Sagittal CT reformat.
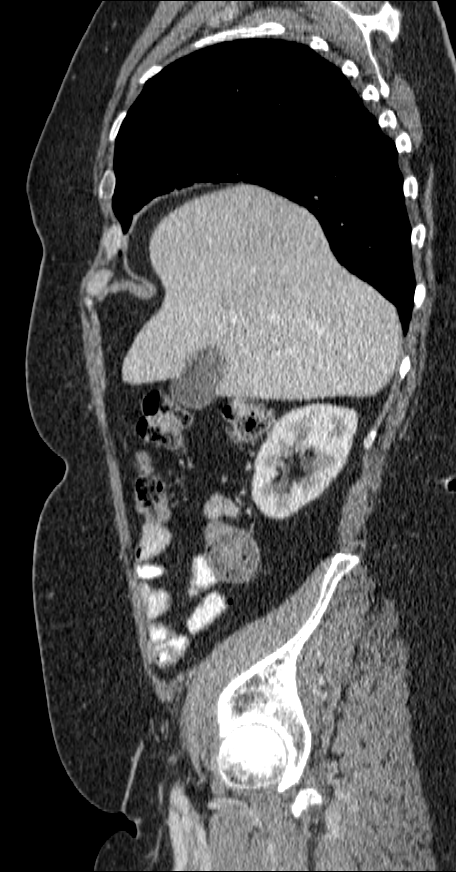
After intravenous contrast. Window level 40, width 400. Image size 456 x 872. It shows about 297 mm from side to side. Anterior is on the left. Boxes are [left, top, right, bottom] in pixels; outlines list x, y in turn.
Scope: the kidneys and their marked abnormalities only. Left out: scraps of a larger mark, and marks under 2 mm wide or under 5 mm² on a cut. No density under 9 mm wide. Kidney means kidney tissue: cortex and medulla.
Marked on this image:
Right kidney [251, 402, 360, 521].
The right kidney shows no marked focal abnormality here.